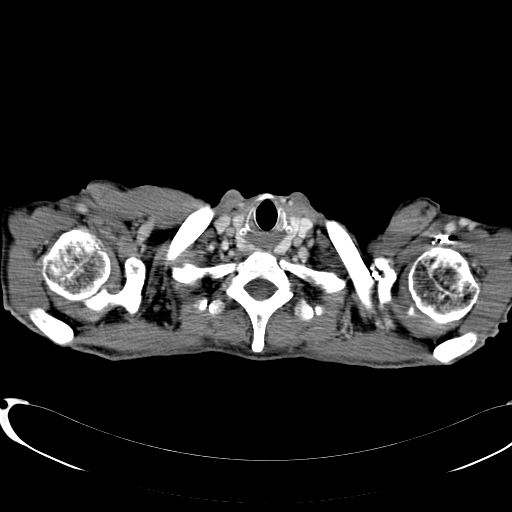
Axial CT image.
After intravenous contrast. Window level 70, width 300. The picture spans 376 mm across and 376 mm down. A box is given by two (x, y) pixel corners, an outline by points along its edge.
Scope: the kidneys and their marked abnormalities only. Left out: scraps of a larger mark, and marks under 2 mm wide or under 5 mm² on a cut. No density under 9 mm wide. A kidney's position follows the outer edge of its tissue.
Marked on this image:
The slice lies above the level of the kidneys, by about 27 cm; no kidney tissue is cut.